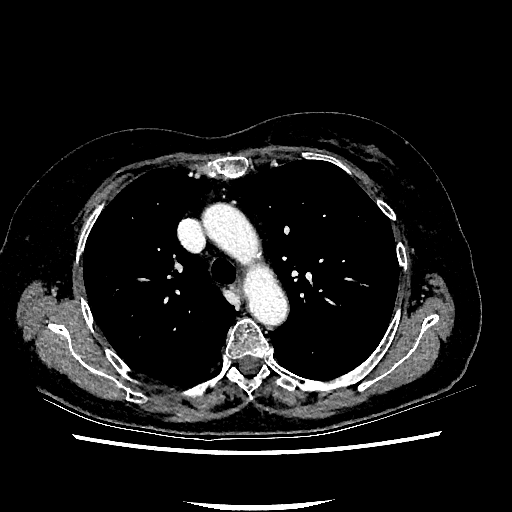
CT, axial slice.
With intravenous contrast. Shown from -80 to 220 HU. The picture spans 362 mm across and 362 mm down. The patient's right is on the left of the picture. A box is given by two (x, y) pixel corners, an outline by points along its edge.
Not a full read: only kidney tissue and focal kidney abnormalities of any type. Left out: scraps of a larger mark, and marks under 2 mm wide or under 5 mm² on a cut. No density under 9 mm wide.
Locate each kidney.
This slice is roughly 18 cm above the level of the kidneys and shows no kidney.
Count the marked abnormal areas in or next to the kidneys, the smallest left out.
None.